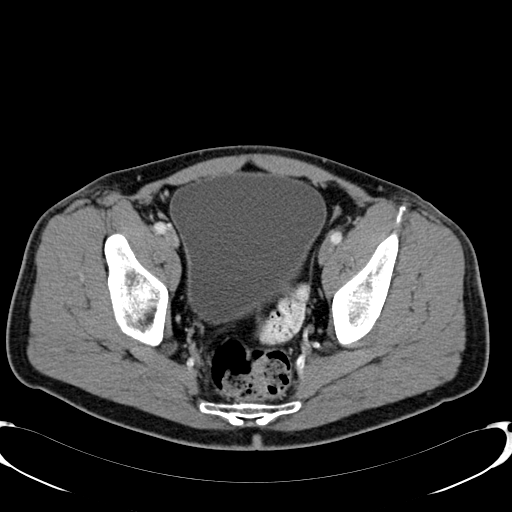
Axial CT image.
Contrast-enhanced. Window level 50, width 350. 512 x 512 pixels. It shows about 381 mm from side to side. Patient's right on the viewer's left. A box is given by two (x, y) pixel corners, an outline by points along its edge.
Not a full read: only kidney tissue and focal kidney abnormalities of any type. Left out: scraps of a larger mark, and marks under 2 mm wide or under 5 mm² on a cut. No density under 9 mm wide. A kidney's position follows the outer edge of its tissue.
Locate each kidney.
No kidney is on this slice, which lies about 16 cm below the level of the kidneys.
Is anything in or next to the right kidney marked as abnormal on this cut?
No.
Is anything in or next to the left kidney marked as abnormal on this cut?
No.